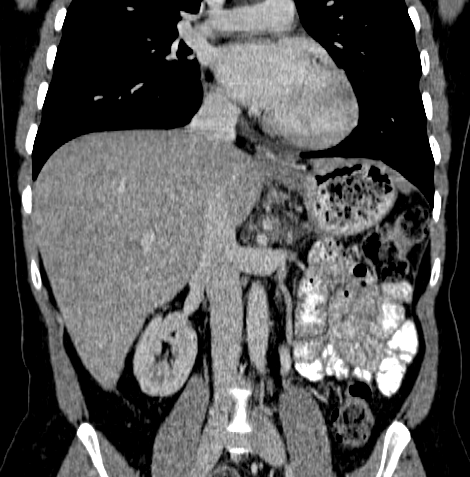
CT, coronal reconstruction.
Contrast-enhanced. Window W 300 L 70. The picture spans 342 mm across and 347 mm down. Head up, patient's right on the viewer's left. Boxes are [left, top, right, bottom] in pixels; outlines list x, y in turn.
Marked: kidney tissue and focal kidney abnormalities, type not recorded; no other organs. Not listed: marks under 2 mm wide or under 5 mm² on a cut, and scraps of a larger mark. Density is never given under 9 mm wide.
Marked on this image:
Right kidney tissue: [131, 312, 199, 398]. The left kidney is not seen on this cut.
The right kidney shows no marked abnormality here.